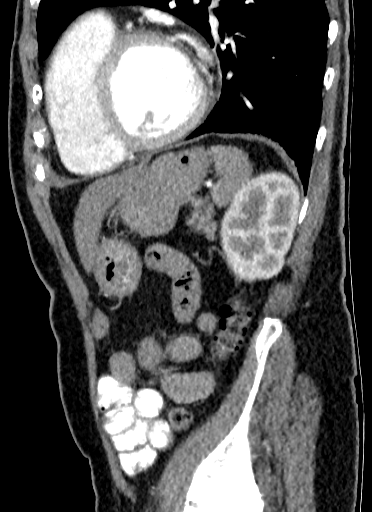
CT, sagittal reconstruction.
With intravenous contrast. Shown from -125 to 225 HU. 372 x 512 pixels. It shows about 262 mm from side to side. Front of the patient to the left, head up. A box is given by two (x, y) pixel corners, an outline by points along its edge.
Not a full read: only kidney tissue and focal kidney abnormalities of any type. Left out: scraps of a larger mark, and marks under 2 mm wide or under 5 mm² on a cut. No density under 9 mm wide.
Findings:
Left kidney tissue: outline (269, 173) (278, 173) (290, 178) (299, 192) (297, 223) (294, 235) (291, 238) (291, 243) (289, 245) (281, 269) (270, 278) (258, 278) (252, 281) (247, 281) (237, 276) (227, 262) (222, 238) (223, 219) (232, 204) (232, 200) (235, 194) (254, 178).
No abnormality is recorded in the left kidney on this cut.